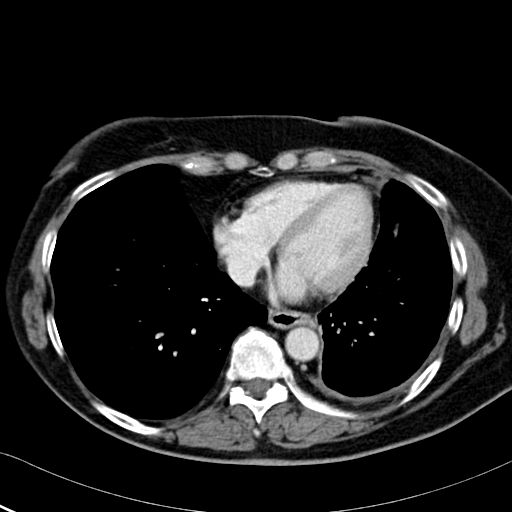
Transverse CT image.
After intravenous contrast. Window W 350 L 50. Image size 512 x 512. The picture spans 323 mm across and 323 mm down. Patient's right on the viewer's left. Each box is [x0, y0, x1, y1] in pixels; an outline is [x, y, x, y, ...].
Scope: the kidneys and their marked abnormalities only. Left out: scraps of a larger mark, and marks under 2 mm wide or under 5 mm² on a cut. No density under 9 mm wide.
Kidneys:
This slice is about 9 cm above the level of the kidneys and shows no kidney.